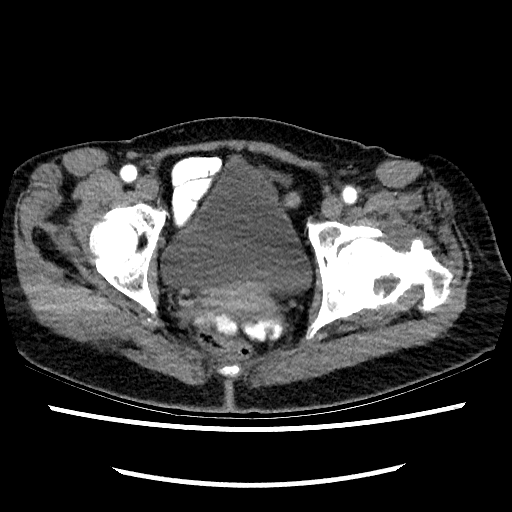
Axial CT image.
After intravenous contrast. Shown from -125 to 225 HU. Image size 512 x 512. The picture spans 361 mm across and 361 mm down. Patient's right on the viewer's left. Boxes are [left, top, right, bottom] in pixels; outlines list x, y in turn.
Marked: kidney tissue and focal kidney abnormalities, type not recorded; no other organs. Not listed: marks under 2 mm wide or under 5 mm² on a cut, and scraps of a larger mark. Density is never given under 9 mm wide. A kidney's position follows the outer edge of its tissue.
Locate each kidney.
The slice lies below the level of the kidneys, by about 13 cm; no kidney tissue is cut.
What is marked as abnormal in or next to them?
None.